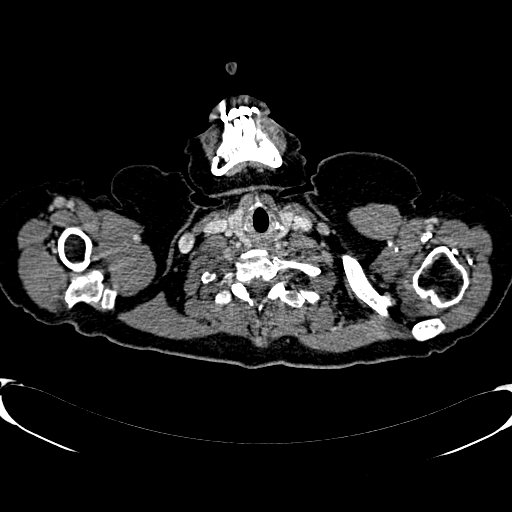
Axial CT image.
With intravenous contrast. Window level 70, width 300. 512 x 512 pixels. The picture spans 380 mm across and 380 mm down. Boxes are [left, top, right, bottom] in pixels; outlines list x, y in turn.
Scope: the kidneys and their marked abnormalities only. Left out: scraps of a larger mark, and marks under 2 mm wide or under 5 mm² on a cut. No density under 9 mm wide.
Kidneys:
The slice lies above the level of the kidneys, by roughly 21 cm; no kidney tissue is cut.